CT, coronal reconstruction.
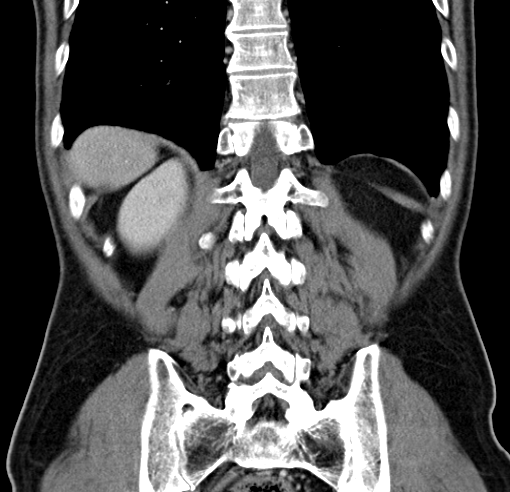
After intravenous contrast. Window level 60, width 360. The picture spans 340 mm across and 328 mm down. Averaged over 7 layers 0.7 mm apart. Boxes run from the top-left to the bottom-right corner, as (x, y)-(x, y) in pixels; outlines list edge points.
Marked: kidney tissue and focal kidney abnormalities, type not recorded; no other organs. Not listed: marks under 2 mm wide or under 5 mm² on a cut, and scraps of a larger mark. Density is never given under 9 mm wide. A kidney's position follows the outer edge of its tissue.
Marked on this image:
The right renal parenchyma is at (116, 158)-(190, 252). The left kidney is not seen on this cut.
The right kidney shows no marked abnormality here.